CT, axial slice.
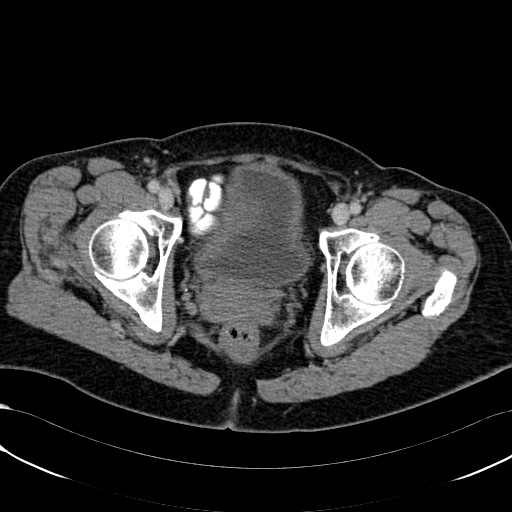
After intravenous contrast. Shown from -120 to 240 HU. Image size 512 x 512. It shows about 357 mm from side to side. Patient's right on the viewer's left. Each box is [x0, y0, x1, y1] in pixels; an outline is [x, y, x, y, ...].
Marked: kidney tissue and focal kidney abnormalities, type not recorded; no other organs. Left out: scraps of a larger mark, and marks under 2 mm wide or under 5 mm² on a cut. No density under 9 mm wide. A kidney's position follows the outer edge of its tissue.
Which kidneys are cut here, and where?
This slice is about 13 cm below the level of the kidneys and shows no kidney.
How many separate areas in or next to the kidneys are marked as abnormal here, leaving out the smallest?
None.